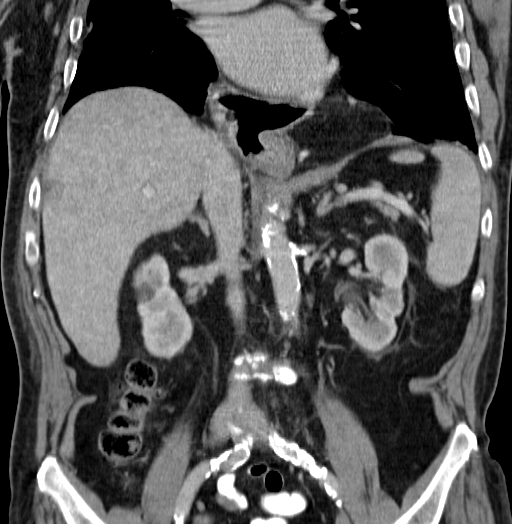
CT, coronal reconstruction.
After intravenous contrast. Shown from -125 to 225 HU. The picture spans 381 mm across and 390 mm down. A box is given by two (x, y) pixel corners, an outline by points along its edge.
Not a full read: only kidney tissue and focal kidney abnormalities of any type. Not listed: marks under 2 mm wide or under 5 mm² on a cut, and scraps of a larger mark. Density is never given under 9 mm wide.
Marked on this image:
Right kidney tissue: outline (151, 254) (160, 254) (163, 256) (169, 272) (169, 284) (176, 292) (187, 313) (190, 316) (192, 322) (192, 331) (190, 338) (182, 349) (170, 359) (164, 357) (155, 357) (147, 350) (144, 342) (144, 334) (142, 331) (142, 320) (138, 313) (138, 304) (148, 301) (154, 294) (154, 290) (146, 285) (142, 285) (135, 288) (134, 287) (134, 280) (137, 273) (137, 269) (149, 259). Left kidney (339, 232)-(411, 355).
15 mm focal abnormality of the right kidney, lateral part, at (135, 284)-(155, 304); mean about 20 HU, hypodense to the adjacent parenchyma (90 HU).